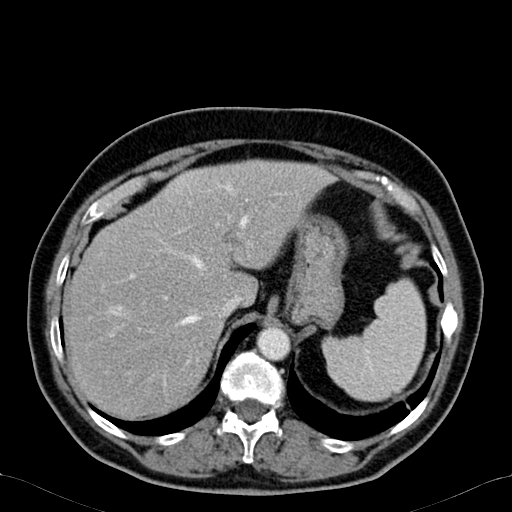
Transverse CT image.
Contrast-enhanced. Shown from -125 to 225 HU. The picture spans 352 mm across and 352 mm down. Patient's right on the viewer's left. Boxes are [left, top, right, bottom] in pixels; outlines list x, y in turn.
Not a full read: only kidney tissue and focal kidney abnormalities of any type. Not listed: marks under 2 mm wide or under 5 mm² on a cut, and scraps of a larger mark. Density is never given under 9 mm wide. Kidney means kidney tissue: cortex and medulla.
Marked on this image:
This slice is roughly 3 cm above the level of the kidney and shows no kidney.